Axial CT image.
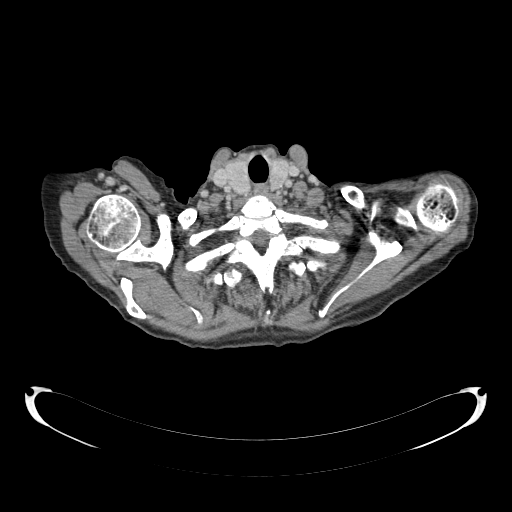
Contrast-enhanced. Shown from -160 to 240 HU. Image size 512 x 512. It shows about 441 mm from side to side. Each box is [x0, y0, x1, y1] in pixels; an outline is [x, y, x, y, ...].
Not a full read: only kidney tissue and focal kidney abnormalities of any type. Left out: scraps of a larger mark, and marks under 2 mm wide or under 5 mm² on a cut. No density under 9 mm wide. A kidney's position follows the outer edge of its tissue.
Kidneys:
No kidney is on this slice, which lies about 22 cm above the level of the kidneys.